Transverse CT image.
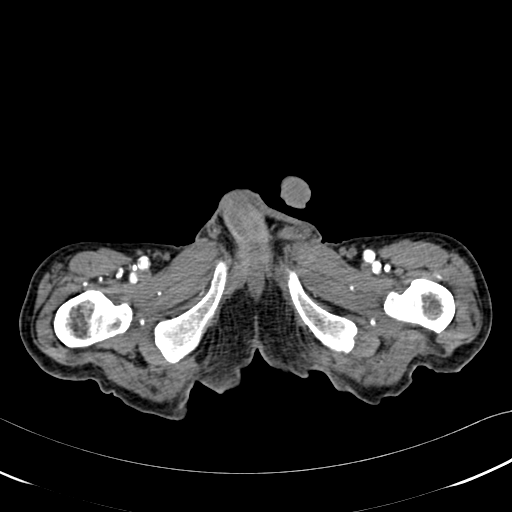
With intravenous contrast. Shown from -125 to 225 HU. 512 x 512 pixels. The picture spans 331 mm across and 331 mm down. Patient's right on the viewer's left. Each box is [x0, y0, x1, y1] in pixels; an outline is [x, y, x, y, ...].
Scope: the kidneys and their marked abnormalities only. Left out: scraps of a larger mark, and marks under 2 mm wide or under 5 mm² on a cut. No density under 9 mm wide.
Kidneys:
This slice is roughly 25 cm below the level of the kidneys and shows no kidney.